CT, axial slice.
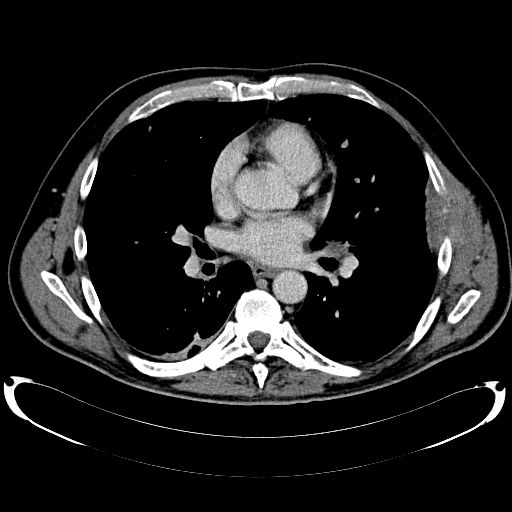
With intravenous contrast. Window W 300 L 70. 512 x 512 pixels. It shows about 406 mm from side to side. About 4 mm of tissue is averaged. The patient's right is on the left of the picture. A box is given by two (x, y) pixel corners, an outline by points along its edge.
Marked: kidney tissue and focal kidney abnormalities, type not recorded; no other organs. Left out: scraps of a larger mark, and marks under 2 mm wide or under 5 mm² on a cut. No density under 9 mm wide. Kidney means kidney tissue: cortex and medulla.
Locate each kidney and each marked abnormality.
No kidney is on this slice, which lies roughly 13 cm above the level of the kidneys.